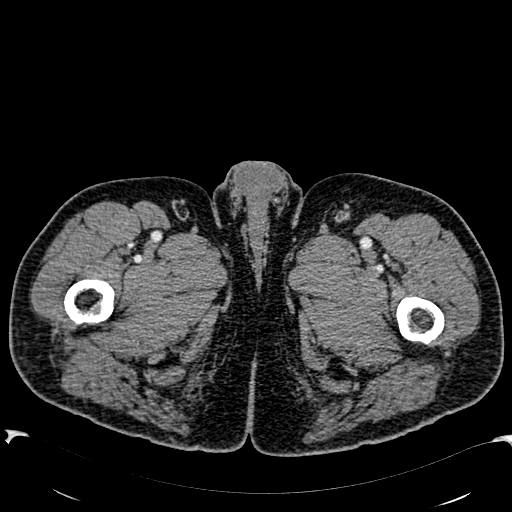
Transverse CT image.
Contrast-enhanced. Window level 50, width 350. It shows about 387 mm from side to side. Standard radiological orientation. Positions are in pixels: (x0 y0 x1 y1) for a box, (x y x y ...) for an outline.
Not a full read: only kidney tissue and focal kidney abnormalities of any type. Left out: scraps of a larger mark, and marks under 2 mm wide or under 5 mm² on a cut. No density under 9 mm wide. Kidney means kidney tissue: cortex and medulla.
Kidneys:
No kidney is on this slice, which lies roughly 27 cm below the level of the kidneys.